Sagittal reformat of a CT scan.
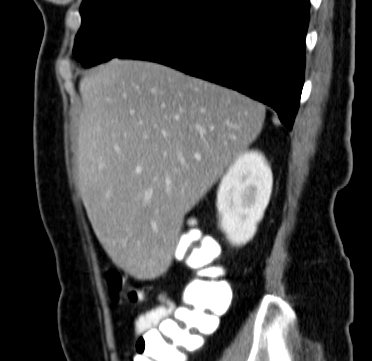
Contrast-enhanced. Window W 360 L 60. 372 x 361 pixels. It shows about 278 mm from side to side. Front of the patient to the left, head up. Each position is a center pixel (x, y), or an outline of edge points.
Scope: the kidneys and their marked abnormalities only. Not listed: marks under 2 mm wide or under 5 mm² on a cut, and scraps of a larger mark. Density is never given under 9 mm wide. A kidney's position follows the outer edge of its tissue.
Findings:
Right kidney tissue: outline (251, 150) (258, 151) (267, 159) (272, 173) (273, 188) (266, 210) (256, 228) (253, 237) (246, 243) (241, 245) (234, 245) (229, 241) (227, 236) (220, 230) (220, 214) (218, 212) (217, 206) (218, 187) (228, 167) (242, 154).
No abnormality is recorded in the right kidney on this cut.